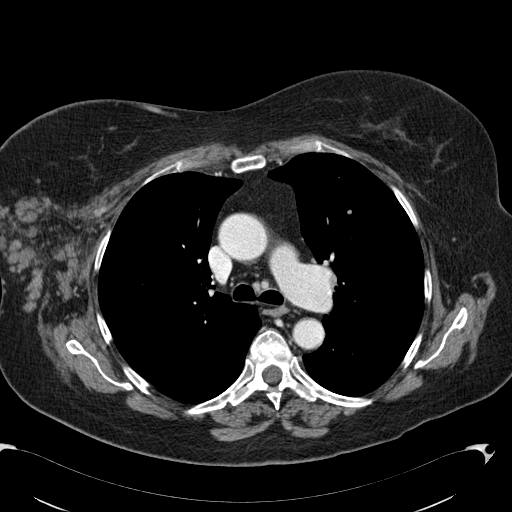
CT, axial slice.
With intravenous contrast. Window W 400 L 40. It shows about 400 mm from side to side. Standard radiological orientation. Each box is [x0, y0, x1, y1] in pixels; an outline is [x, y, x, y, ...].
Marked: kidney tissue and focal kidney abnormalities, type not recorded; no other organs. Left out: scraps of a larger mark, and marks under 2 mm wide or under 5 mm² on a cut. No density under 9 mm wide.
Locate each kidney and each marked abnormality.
No kidney is on this slice, which lies roughly 15 cm above the level of the kidneys.